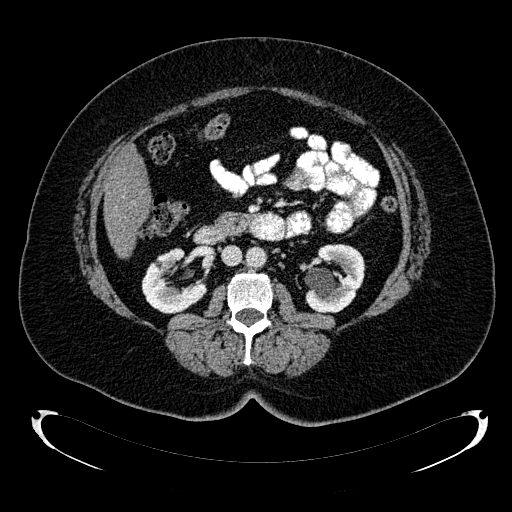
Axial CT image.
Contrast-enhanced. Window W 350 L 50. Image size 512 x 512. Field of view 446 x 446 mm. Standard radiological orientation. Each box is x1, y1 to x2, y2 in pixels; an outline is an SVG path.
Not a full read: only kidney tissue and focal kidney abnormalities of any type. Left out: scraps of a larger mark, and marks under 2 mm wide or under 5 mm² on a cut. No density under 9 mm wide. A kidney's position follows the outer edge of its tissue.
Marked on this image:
The right renal parenchyma is at x1=140 y1=247 x2=209 y2=316; the slice crosses its middle third. Left kidney tissue: outline M328 245H344L354 248L362 255L364 261V278L362 284L356 291V296L354 300L346 308L336 313L316 311L312 309L307 302V294L310 290L318 295L321 296L329 294L340 286L341 279L345 278L347 275L342 267L338 263L330 261L332 259H331H323L319 256V249Z, cut through its middle third.
| Finding and side | Description | Size on this cut | Attenuation | Position |
|---|---|---|---|---|
| lesion, right kidney | anterior part | 0.9 x 0.8 cm | - | x1=153 y1=259 x2=164 y2=271 |
| area marked in the renal sinus, left kidney | lesion or part of the collecting system, not told apart | - | about 15 HU inside, close to water in density | x1=304 y1=265 x2=335 y2=296 |